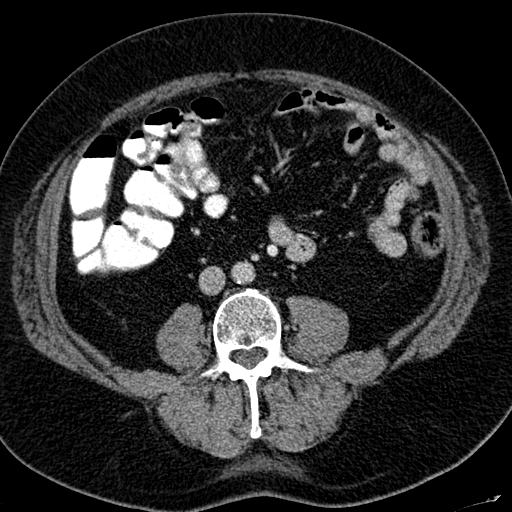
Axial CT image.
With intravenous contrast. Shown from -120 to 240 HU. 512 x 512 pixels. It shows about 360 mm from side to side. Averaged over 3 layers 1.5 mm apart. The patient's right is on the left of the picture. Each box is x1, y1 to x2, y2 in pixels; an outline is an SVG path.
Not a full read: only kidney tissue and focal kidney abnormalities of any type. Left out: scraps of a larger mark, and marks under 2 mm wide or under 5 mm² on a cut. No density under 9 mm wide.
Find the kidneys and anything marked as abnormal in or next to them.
The slice lies below the level of the kidneys, by less than 3 cm; no kidney tissue is cut.